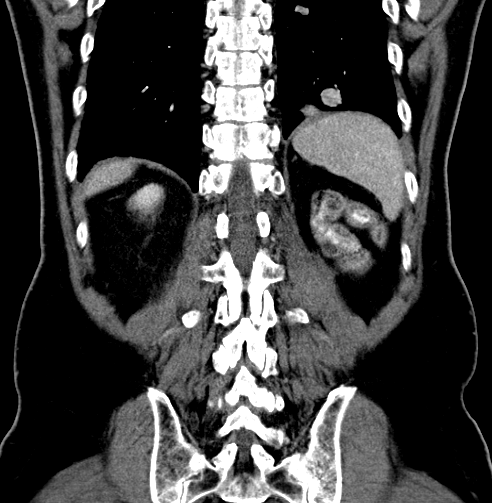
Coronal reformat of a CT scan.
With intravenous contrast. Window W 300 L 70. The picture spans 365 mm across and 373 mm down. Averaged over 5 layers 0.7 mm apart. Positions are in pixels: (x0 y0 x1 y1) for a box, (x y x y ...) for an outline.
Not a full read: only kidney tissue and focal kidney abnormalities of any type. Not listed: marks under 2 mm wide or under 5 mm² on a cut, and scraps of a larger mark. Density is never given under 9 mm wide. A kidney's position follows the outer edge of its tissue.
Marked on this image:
Right kidney (131 182 164 211). The left kidney is not seen on this cut.
No abnormality is recorded in the right kidney on this cut.